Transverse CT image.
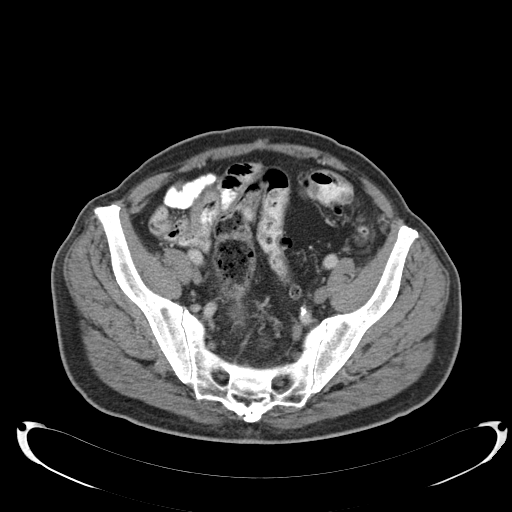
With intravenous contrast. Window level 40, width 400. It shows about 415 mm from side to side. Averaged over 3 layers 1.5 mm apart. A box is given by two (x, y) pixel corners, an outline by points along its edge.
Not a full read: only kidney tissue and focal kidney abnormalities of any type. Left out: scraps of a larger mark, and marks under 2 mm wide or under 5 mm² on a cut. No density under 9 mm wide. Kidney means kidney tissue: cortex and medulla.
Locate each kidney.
This slice is roughly 9 cm below the level of the kidneys and shows no kidney.
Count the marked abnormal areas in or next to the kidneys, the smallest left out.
None.